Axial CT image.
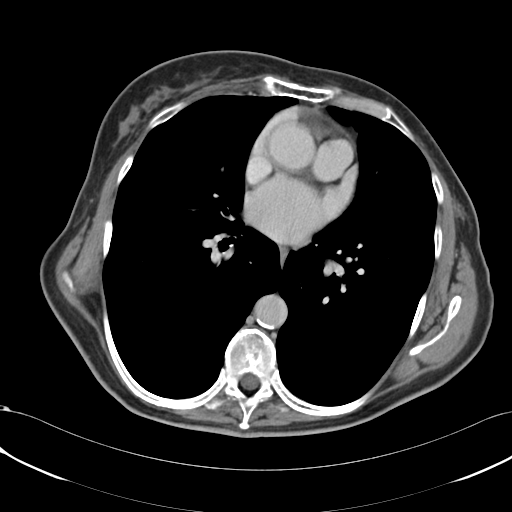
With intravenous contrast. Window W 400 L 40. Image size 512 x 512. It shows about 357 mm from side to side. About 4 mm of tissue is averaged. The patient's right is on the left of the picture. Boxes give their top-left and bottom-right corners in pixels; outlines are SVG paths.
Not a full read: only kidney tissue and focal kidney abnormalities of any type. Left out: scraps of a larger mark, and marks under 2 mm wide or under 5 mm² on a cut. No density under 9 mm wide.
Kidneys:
This slice is roughly 15 cm above the level of the kidneys and shows no kidney.